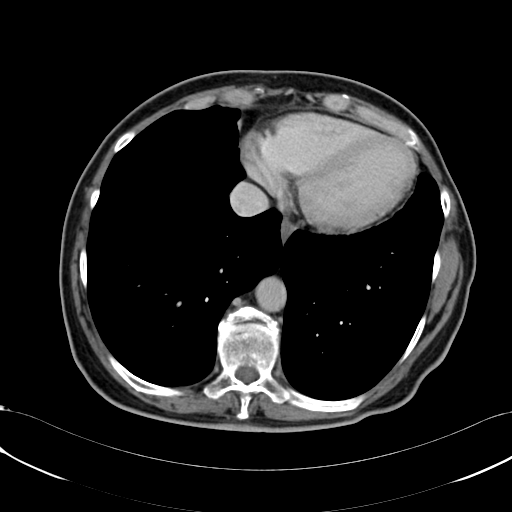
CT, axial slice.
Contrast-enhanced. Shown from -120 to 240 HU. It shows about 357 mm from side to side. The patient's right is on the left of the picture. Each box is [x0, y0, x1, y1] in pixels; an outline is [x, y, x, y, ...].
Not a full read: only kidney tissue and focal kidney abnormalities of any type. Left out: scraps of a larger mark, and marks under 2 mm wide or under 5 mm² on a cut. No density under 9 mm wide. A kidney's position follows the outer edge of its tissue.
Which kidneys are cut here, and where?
No kidney is on this slice, which lies roughly 9 cm above the level of the kidneys.
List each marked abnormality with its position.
None.